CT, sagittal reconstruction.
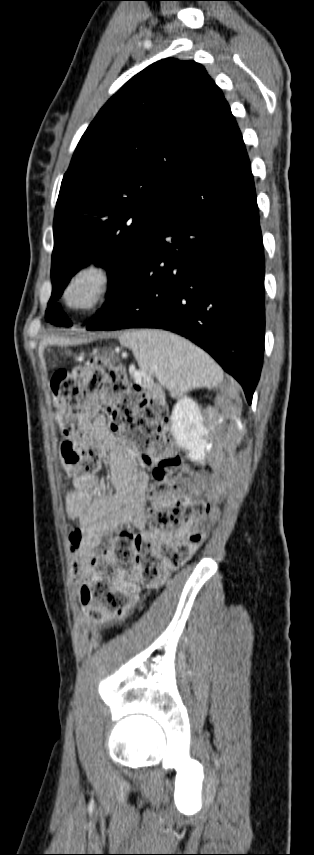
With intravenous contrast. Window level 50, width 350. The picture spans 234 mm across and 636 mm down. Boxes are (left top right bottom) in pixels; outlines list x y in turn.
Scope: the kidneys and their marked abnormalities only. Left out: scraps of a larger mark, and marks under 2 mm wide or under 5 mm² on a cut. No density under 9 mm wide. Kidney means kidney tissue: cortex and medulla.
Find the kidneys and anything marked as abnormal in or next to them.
Left kidney tissue: outline (184 399 191 399 199 406 201 414 205 417 205 424 208 426 208 435 203 437 208 440 204 446 201 458 198 460 193 459 189 451 179 443 172 431 172 413 175 406).
9.2 x 4.3 cm abnormality of the left kidney, outline (223 381 233 381 238 385 238 390 240 392 239 397 238 399 234 399 231 402 237 403 239 405 241 418 244 421 247 433 245 437 241 439 242 441 237 449 235 465 236 476 233 483 233 487 229 489 230 492 227 494 228 496 226 498 221 499 220 504 212 504 208 498 193 498 204 496 204 494 188 494 184 491 183 488 179 487 185 482 192 482 194 481 182 480 181 478 184 478 186 476 184 472 199 472 201 470 207 470 210 474 213 474 215 472 214 469 211 466 207 465 208 463 204 460 203 456 207 455 209 450 214 448 210 447 212 445 203 436 208 434 208 427 205 425 206 421 205 418 202 415 202 411 207 407 213 407 216 404 216 396 219 393 219 387 222 385 221 383); mean about 65 HU, hypodense to the adjacent parenchyma (160 HU).